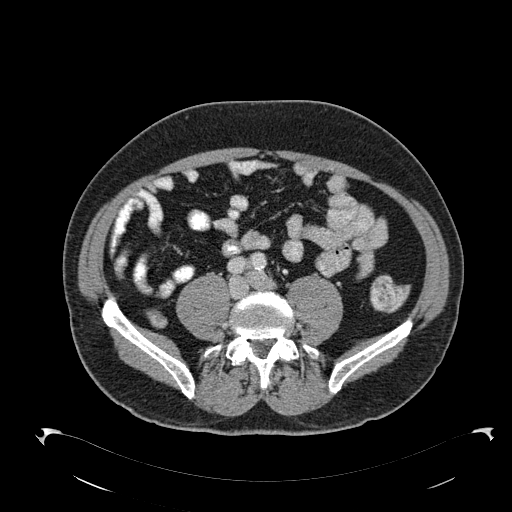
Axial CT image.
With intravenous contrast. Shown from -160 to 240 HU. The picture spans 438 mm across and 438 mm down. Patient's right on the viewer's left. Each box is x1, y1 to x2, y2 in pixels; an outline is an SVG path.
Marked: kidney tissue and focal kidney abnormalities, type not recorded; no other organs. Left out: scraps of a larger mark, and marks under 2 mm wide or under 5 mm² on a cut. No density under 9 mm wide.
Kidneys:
The slice lies below the level of the kidneys, by roughly 3 cm; no kidney tissue is cut.